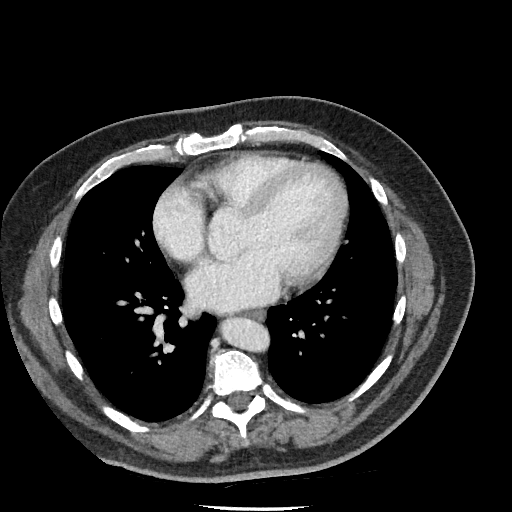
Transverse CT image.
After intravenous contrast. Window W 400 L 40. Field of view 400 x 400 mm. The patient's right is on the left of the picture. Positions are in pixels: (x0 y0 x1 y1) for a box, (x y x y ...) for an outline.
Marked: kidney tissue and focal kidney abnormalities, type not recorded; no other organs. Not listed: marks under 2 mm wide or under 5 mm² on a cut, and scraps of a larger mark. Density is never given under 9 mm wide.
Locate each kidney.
No kidney is on this slice, which lies about 7 cm above the level of the kidney.
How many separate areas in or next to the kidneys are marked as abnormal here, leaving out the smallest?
None.